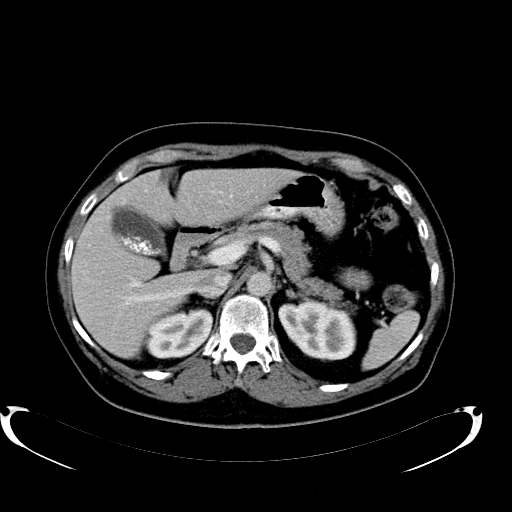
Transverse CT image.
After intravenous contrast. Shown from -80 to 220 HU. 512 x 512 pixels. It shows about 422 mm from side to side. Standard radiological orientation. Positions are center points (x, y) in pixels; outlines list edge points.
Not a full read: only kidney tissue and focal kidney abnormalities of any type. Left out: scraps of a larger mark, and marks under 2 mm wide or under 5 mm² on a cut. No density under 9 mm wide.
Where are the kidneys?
Right kidney tissue: outline (193, 311) (206, 311) (209, 312) (212, 316) (212, 327) (210, 334) (195, 349) (195, 351) (188, 355) (184, 355) (183, 357) (169, 358) (158, 358) (150, 353) (148, 341) (150, 336) (152, 335) (150, 332) (152, 331) (154, 324) (159, 322) (161, 319) (170, 317) (173, 314) (188, 314), at the level of its upper third. Left kidney tissue: outline (306, 302) (320, 303) (323, 306) (345, 313) (351, 320) (355, 331) (355, 345) (353, 352) (348, 357) (332, 360) (314, 358) (303, 352) (290, 339) (288, 333) (285, 331) (283, 325) (280, 322) (279, 308) (284, 305) (299, 306) (302, 303), at the level of its upper third.
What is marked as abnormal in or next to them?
No focal lesion is recorded in either kidney on this cut.